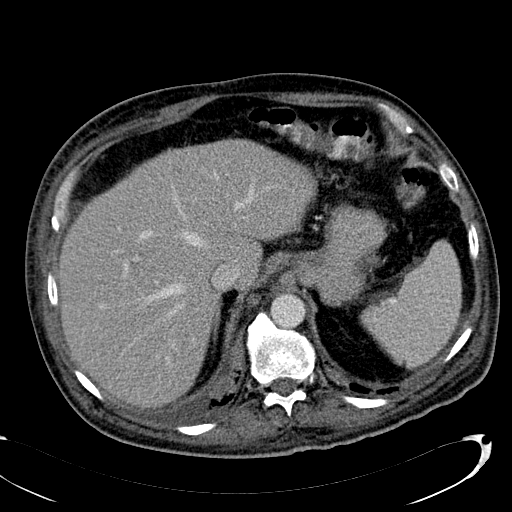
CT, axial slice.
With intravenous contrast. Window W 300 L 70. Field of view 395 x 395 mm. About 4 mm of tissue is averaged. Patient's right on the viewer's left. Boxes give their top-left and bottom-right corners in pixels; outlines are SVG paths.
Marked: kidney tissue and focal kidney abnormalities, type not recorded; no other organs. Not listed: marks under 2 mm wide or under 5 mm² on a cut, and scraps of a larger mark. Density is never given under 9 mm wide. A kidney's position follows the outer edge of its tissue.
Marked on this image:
The slice lies above the level of the kidneys, by less than 3 cm; no kidney tissue is cut.